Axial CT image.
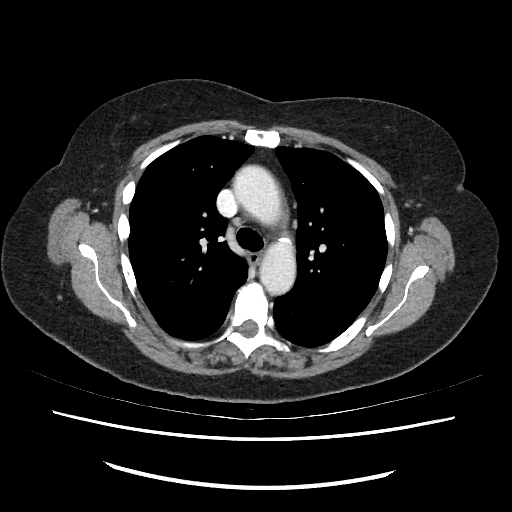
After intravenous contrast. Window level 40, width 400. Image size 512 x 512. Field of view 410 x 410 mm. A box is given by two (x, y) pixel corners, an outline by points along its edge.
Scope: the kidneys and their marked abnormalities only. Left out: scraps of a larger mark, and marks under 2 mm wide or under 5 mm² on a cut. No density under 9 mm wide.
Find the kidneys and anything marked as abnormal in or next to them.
No kidney is on this slice, which lies about 16 cm above the level of the kidneys.